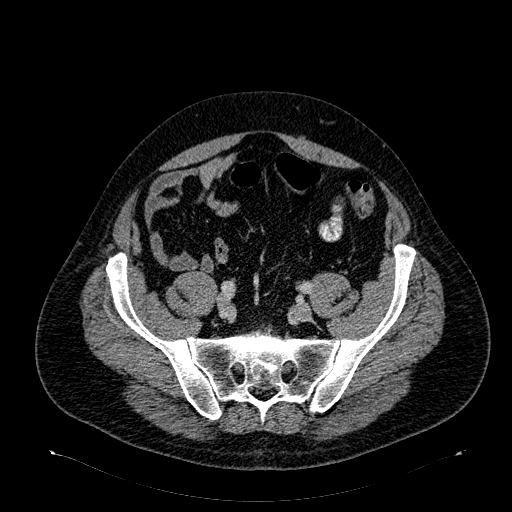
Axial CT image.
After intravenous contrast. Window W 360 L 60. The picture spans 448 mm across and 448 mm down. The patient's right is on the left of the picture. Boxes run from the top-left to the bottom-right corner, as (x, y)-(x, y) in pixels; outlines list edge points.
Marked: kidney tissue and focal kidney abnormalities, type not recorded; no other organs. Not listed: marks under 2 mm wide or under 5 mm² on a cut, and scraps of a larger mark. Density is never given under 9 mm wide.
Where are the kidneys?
The slice lies below the level of the kidneys, by roughly 11 cm; no kidney tissue is cut.
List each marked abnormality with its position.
None.